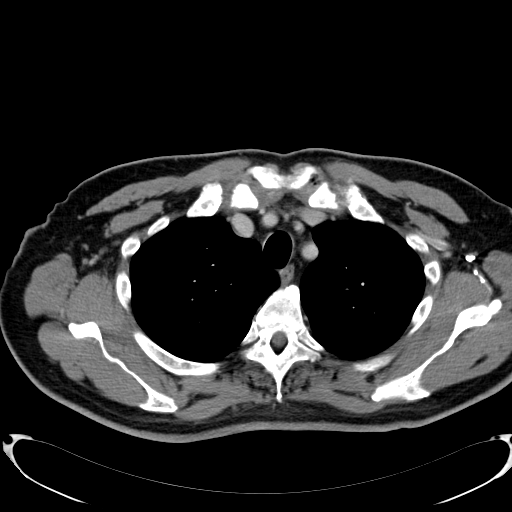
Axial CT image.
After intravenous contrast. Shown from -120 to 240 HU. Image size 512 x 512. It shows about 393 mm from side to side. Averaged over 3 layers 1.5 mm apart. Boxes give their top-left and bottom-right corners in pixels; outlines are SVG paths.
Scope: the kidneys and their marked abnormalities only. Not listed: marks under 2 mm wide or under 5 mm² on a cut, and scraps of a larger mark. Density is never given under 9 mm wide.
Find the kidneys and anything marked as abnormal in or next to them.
No kidney is on this slice, which lies about 25 cm above the level of the kidneys.